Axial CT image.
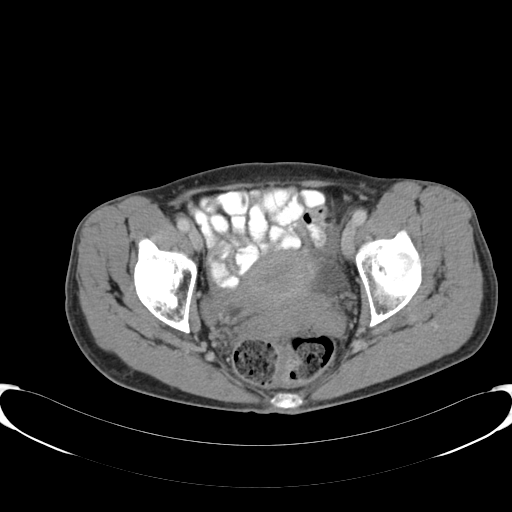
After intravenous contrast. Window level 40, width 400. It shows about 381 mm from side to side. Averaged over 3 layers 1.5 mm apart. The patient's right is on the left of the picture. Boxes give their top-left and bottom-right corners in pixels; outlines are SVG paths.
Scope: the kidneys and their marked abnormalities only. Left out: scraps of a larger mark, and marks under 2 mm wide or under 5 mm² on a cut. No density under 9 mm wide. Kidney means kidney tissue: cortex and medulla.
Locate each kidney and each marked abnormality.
The slice lies below the level of the kidneys, by about 11 cm; no kidney tissue is cut.